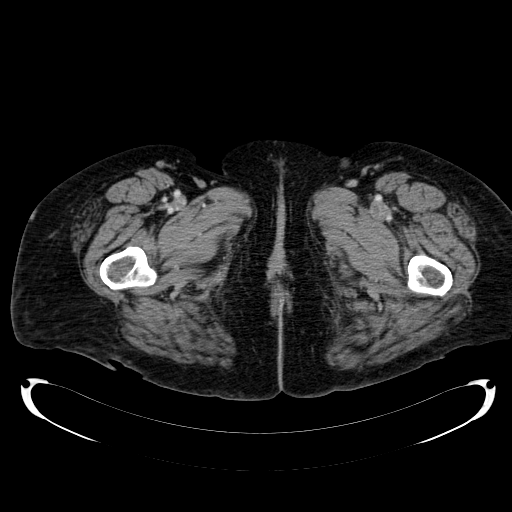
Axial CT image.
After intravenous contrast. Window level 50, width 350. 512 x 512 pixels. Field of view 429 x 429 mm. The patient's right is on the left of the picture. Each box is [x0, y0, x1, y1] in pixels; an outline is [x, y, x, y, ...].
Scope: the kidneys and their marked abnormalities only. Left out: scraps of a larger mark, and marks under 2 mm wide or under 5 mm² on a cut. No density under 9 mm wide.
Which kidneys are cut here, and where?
This slice is about 24 cm below the level of the kidney and shows no kidney.
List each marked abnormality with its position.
None.